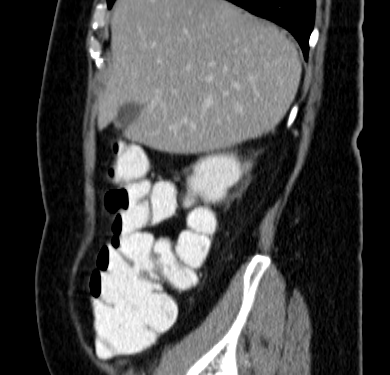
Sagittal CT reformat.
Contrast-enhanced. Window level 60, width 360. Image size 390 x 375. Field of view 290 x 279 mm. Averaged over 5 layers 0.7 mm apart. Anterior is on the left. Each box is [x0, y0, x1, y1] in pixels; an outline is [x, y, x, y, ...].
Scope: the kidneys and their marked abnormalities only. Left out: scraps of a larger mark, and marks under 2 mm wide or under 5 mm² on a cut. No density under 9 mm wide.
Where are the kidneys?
Right kidney [188, 153, 243, 202].
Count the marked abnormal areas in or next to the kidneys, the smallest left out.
None.
No focal abnormality is recorded in the right kidney on this cut.